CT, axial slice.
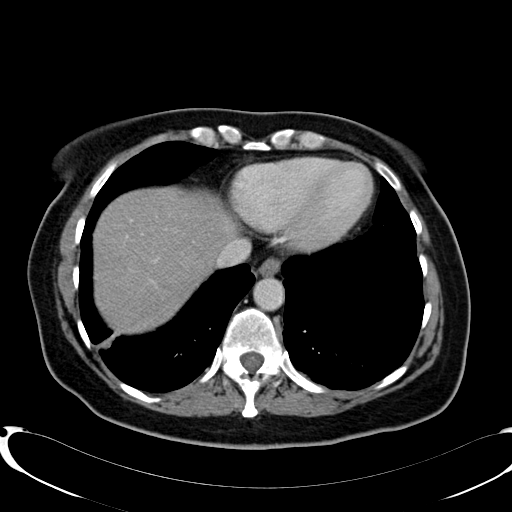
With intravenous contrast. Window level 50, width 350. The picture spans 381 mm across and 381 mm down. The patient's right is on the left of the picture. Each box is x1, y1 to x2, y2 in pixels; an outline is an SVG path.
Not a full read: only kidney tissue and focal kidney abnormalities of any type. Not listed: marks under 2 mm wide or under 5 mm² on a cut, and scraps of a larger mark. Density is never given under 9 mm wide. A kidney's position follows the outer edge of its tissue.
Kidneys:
The slice lies above the level of the kidneys, by about 5 cm; no kidney tissue is cut.